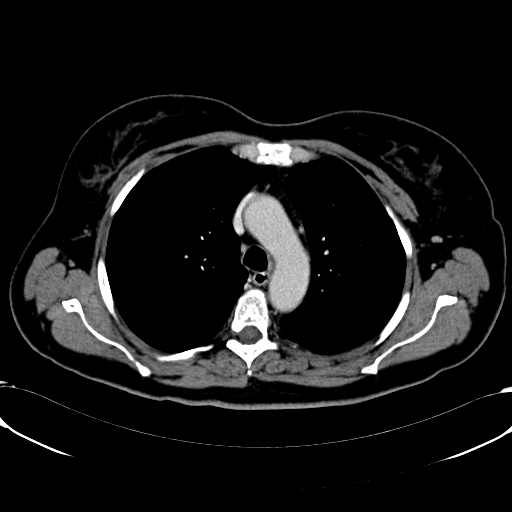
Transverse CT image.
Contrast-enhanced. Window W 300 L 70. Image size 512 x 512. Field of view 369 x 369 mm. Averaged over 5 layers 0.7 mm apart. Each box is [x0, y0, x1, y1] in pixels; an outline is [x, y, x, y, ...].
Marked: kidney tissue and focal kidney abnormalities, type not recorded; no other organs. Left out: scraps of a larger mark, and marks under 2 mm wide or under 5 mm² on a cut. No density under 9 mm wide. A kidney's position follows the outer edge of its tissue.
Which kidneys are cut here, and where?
No kidney is on this slice, which lies roughly 18 cm above the level of the kidneys.
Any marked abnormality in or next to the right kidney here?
No.
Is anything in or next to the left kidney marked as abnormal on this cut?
No.